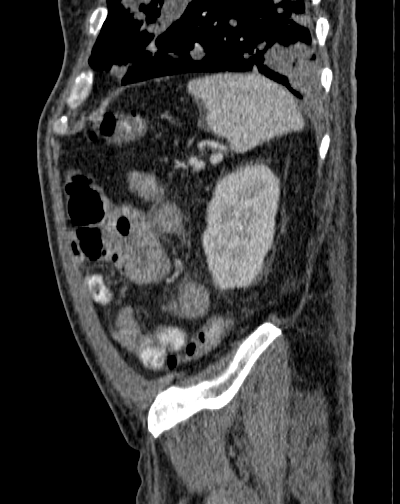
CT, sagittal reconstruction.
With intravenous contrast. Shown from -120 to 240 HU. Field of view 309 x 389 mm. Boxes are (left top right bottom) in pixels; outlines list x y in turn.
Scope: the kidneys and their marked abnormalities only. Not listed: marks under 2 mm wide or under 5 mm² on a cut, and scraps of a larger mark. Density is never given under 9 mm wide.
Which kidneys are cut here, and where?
Left kidney tissue: (200 161 282 294).
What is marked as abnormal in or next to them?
None to list on this cut.